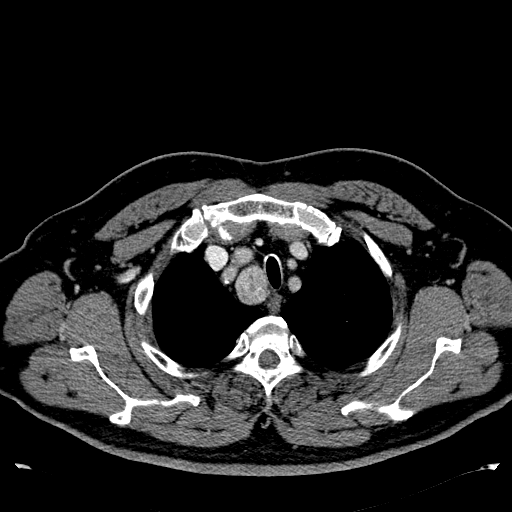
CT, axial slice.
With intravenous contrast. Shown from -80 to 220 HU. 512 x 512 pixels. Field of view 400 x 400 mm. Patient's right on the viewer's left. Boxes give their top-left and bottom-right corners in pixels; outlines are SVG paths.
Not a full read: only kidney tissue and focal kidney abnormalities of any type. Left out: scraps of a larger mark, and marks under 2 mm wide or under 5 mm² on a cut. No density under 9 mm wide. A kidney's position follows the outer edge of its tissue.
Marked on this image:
No kidney is on this slice, which lies roughly 24 cm above the level of the kidneys.